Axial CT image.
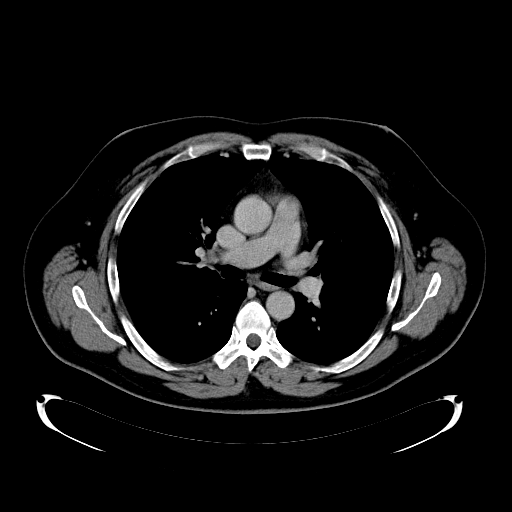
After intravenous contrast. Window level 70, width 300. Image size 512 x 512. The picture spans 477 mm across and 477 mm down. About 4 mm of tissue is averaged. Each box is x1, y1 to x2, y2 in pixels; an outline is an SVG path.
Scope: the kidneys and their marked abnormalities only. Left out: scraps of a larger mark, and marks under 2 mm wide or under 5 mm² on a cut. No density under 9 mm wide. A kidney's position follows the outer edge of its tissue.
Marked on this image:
No kidney is on this slice, which lies about 16 cm above the level of the kidneys.